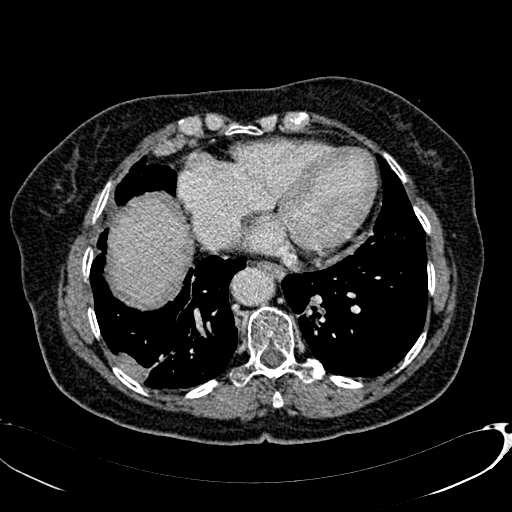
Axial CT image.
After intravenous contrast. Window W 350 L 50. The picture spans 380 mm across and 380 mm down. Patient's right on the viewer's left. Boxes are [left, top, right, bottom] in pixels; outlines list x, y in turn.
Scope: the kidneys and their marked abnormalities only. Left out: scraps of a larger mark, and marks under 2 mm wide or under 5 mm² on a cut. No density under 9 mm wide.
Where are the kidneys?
No kidney is on this slice, which lies roughly 8 cm above the level of the kidneys.
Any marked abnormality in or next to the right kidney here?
No.
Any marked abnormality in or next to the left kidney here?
No.